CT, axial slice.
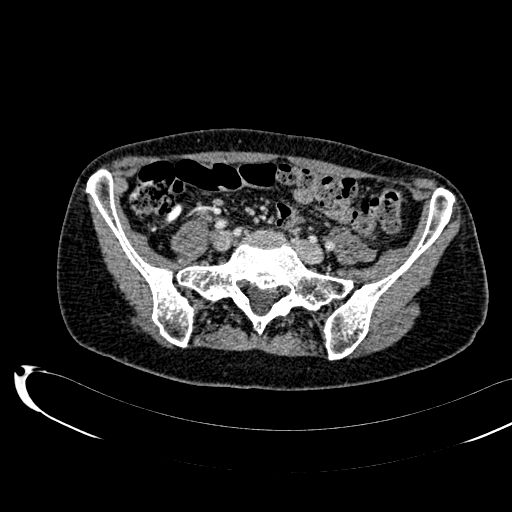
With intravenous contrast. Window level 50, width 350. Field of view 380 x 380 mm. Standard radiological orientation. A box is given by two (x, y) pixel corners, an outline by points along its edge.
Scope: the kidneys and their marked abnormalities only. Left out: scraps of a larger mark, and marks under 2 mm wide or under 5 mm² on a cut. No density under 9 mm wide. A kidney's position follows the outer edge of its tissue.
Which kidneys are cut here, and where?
This slice is about 8 cm below the level of the kidneys and shows no kidney.
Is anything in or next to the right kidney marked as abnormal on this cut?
No.
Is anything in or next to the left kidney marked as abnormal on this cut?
No.